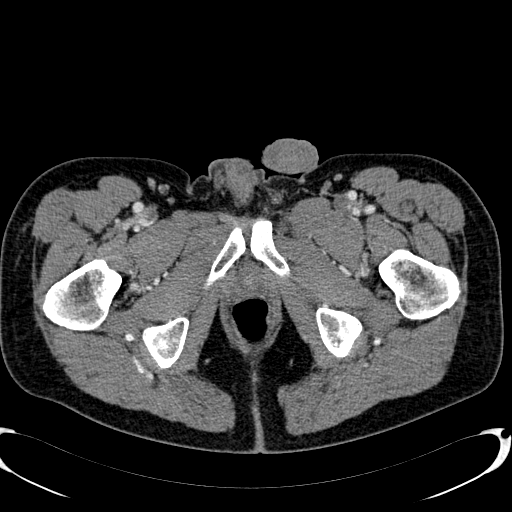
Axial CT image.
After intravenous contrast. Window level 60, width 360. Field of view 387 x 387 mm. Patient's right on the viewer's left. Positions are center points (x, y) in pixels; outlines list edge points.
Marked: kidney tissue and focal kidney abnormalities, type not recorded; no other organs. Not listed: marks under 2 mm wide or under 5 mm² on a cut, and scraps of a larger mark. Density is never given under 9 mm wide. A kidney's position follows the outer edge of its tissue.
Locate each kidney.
No kidney is on this slice, which lies roughly 26 cm below the level of the kidney.
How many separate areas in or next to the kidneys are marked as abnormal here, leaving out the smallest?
None.